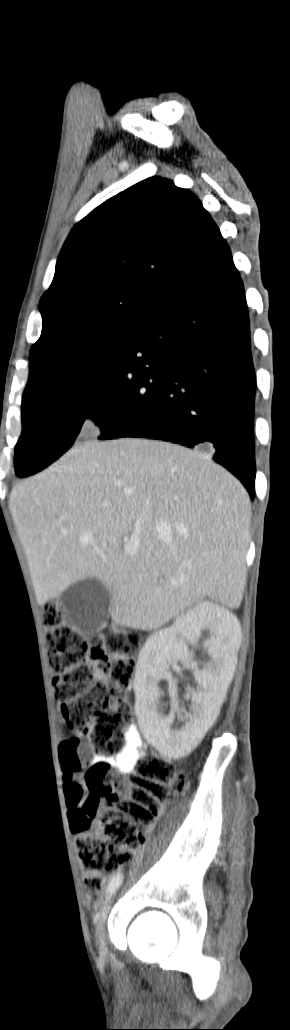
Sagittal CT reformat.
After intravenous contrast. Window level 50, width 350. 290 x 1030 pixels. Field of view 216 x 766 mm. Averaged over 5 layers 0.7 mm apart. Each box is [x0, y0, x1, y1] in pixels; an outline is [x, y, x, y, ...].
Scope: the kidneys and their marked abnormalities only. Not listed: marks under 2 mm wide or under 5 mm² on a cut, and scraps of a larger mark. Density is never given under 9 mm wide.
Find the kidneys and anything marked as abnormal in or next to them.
Right kidney tissue: [132, 599, 244, 762].
No focal abnormality is marked in the right kidney on this image.